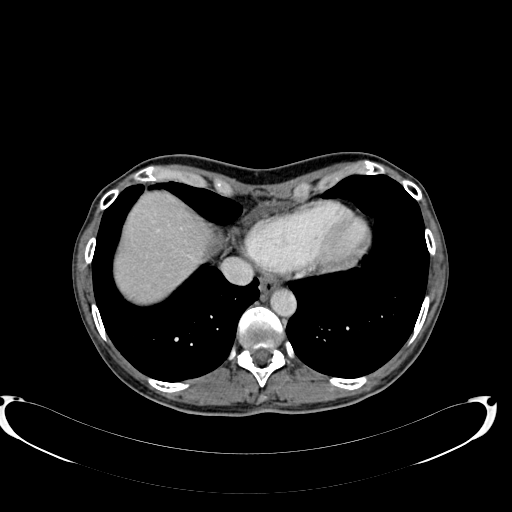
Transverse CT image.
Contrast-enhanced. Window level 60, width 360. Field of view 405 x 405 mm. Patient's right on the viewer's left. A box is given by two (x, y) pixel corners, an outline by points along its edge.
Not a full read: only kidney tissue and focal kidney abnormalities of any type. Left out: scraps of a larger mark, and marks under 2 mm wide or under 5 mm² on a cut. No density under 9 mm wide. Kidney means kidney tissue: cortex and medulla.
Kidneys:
No kidney is on this slice, which lies roughly 5 cm above the level of the kidney.